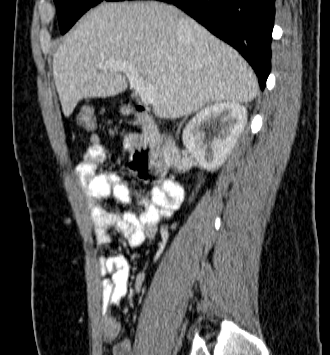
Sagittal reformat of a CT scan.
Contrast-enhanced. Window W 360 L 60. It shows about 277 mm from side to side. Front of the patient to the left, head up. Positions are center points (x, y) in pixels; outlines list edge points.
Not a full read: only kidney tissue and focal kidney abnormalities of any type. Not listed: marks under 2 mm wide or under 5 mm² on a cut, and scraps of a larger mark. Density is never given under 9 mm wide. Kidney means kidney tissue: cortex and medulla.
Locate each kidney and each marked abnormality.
Right kidney tissue: outline (228, 102) (232, 102) (234, 104) (241, 104) (247, 116) (243, 134) (238, 140) (234, 152) (217, 171) (204, 171) (196, 166) (191, 166) (188, 162) (188, 150) (183, 144) (184, 129) (195, 116) (205, 109) (215, 104) (226, 104).
No focal abnormality is marked in the right kidney on this image.